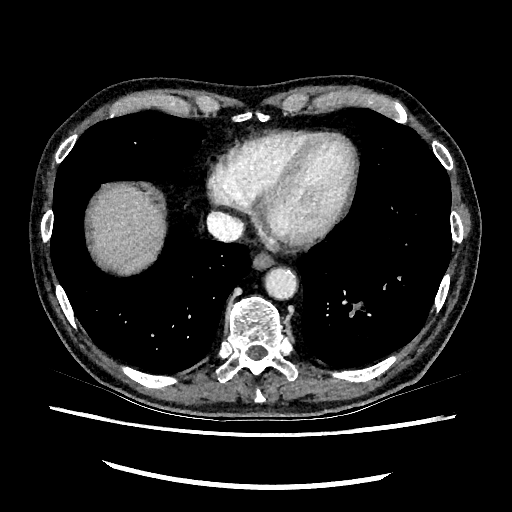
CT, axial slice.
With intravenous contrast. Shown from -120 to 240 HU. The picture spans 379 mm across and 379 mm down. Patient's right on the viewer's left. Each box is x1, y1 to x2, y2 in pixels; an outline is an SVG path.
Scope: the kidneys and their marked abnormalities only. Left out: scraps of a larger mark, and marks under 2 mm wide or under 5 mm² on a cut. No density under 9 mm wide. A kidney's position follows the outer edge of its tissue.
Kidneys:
The slice lies above the level of the kidneys, by about 7 cm; no kidney tissue is cut.